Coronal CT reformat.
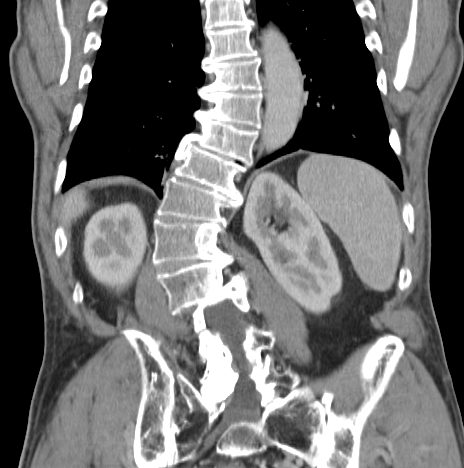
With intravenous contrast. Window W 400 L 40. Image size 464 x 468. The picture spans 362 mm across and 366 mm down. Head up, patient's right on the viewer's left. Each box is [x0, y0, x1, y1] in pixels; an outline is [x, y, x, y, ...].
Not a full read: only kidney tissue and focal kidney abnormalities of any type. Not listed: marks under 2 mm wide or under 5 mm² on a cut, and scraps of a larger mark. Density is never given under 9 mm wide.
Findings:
Right kidney tissue: outline [125, 202, 136, 206, 140, 211, 146, 228, 147, 244, 145, 253, 136, 276, 124, 289, 115, 290, 98, 282, 91, 274, 86, 265, 83, 254, 84, 236, 88, 223, 98, 211, 103, 209, 107, 205, 121, 204]. Left kidney tissue: outline [263, 172, 272, 172, 278, 175, 294, 190, 296, 190, 299, 195, 302, 196, 305, 202, 311, 207, 315, 216, 324, 229, 331, 247, 338, 260, 338, 265, 343, 280, 342, 289, 331, 300, 329, 309, 324, 313, 316, 314, 305, 310, 285, 291, 267, 267, 255, 243, 252, 242, 244, 231, 243, 216, 247, 197, 250, 193, 252, 184, 258, 175].
No focal abnormality is marked in either kidney on this image.